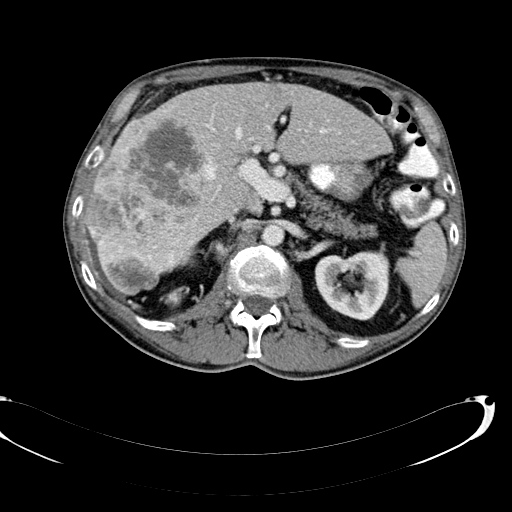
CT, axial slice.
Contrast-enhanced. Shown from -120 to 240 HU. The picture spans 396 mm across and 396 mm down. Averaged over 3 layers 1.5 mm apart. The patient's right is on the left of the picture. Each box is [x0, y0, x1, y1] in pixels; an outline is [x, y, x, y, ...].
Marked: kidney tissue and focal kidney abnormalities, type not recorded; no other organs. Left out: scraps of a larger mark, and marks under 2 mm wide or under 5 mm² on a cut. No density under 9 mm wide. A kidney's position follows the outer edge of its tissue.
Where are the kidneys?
The right renal fossa holds no kidney. Left kidney tissue: [313, 250, 391, 322].
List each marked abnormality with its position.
No focal lesion is recorded in the left kidney on this cut.